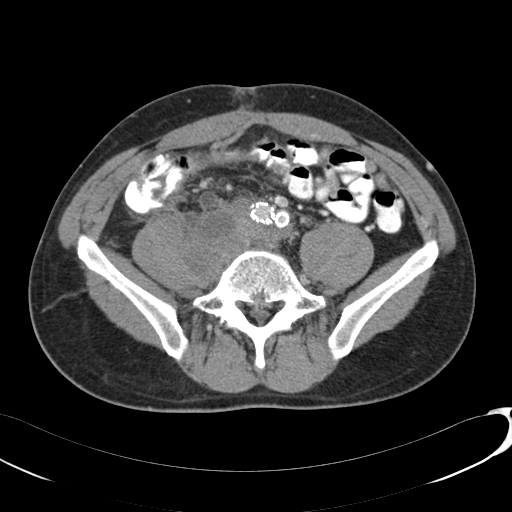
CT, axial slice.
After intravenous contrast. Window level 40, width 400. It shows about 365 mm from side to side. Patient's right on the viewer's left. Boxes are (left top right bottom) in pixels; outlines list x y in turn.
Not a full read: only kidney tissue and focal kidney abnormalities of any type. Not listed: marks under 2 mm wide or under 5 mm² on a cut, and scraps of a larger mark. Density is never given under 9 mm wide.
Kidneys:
This slice is roughly 6 cm below the level of the kidneys and shows no kidney.